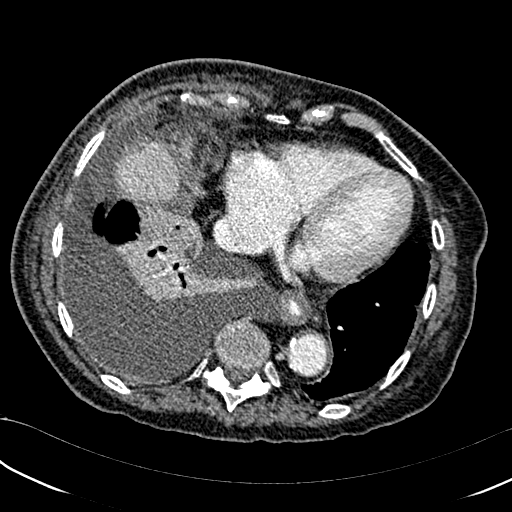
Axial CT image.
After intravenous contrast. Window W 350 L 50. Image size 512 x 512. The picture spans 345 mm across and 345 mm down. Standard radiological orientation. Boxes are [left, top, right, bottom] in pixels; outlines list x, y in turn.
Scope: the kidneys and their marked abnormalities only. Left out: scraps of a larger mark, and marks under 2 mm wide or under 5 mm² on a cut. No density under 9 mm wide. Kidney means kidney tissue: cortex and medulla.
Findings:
No kidney is on this slice, which lies about 5 cm above the level of the kidney.